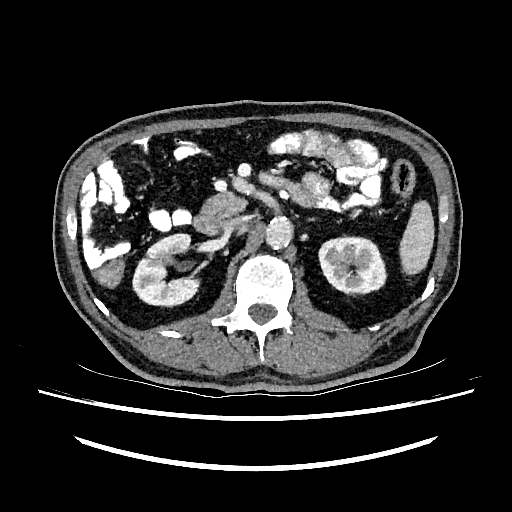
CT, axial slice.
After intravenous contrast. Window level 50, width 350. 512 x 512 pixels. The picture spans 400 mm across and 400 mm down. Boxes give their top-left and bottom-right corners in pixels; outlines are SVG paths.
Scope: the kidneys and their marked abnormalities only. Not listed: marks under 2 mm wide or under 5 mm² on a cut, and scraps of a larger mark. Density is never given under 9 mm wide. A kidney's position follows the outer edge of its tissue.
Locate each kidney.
Right kidney tissue: x1=130 y1=230 x2=202 y2=309, at the level of its middle third. Left kidney tissue: x1=317 y1=236 x2=389 y2=298; the slice crosses its upper third.
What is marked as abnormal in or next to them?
No abnormality is recorded in either kidney on this cut.